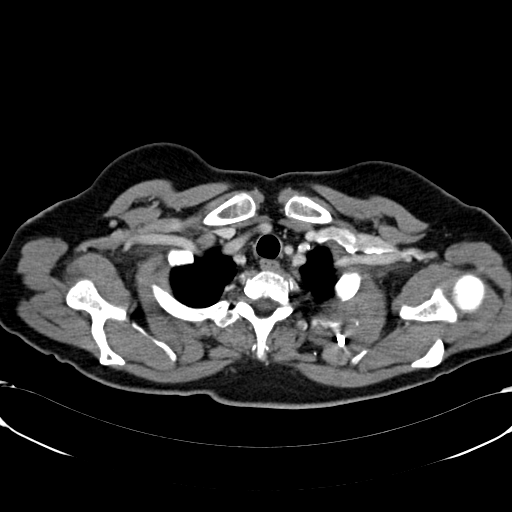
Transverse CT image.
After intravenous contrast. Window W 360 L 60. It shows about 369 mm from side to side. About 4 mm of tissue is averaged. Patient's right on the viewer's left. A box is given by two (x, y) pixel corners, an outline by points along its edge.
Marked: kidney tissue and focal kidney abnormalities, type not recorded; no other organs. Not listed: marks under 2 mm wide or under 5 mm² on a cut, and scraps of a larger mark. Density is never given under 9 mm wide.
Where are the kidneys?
The slice lies above the level of the kidneys, by roughly 23 cm; no kidney tissue is cut.
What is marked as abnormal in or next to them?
None.